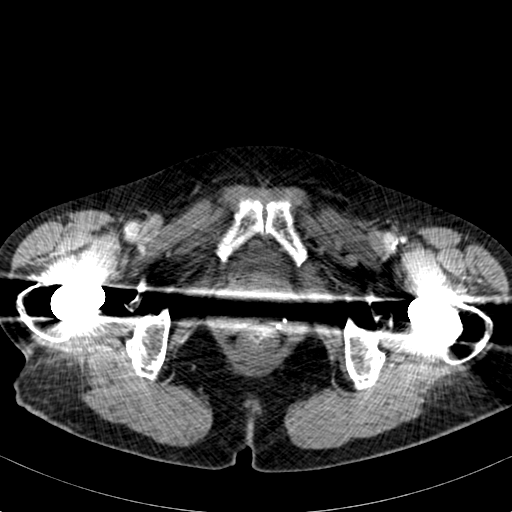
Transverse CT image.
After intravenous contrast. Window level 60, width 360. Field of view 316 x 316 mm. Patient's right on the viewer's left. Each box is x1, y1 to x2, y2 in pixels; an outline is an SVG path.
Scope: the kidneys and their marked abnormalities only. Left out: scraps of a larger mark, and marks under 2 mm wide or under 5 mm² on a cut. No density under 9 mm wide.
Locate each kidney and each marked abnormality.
This slice is roughly 20 cm below the level of the kidneys and shows no kidney.